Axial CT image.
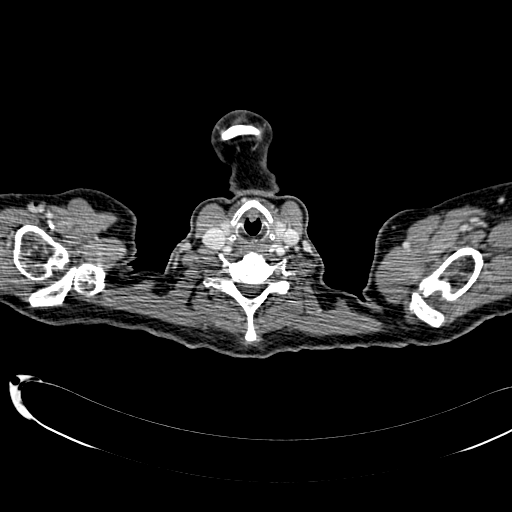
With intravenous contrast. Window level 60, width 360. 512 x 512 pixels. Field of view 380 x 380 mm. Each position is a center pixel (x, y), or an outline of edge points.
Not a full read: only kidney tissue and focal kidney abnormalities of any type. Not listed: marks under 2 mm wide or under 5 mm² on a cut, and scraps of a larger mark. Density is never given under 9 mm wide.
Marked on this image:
This slice is about 27 cm above the level of the kidneys and shows no kidney.